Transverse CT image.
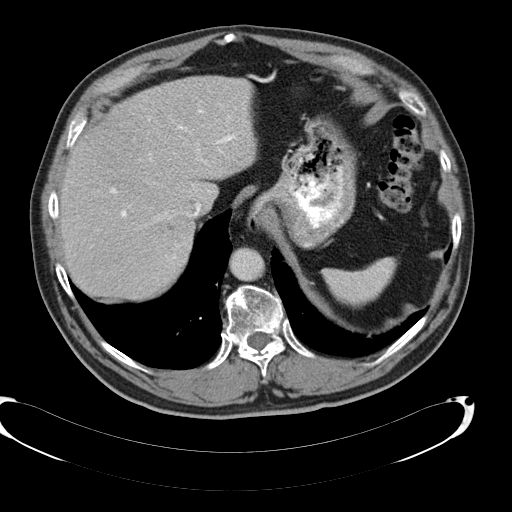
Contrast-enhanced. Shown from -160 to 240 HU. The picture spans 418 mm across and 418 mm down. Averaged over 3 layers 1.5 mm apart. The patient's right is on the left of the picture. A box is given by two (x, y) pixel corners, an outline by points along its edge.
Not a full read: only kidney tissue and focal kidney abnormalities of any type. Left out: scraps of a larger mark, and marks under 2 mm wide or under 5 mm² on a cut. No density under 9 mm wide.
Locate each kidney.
This slice is about 5 cm above the level of the kidneys and shows no kidney.
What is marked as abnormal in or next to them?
None.